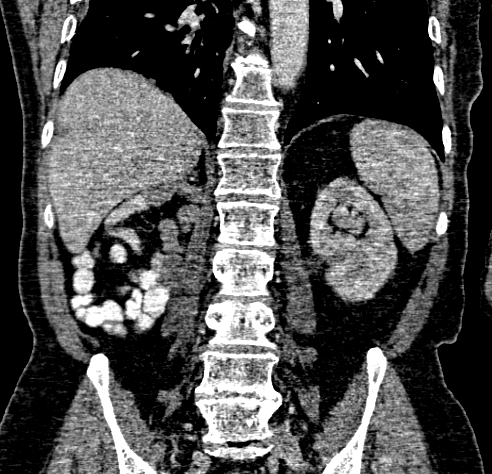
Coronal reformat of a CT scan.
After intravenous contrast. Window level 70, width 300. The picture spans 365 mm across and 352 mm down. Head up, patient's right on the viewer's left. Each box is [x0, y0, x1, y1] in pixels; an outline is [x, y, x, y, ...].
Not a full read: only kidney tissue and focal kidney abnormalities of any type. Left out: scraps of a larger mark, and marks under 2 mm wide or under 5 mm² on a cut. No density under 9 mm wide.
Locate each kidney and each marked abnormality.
No right kidney on this image. Left kidney tissue: outline [339, 177, 345, 177, 352, 180, 368, 192, 386, 215, 386, 218, 394, 232, 394, 240, 397, 249, 395, 270, 384, 286, 373, 298, 364, 303, 350, 302, 333, 290, 329, 282, 322, 275, 328, 267, 329, 263, 323, 258, 313, 253, 313, 246, 310, 238, 311, 220, 318, 195, 326, 186].
Focal abnormality of the left kidney, medial part, 19 by 15 mm, at [302, 252, 330, 275]; about -20 HU inside, hypodense to the adjacent parenchyma (85 HU).